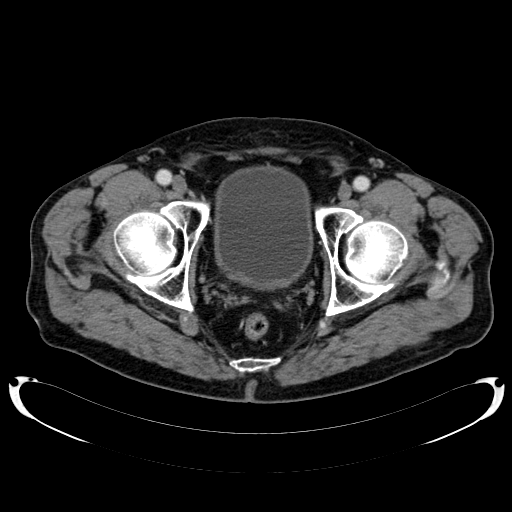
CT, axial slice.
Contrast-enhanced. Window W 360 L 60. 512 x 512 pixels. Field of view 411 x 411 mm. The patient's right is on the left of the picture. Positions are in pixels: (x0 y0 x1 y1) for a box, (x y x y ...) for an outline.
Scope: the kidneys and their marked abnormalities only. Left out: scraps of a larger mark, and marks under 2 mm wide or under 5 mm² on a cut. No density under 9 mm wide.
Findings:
This slice is roughly 15 cm below the level of the kidneys and shows no kidney.